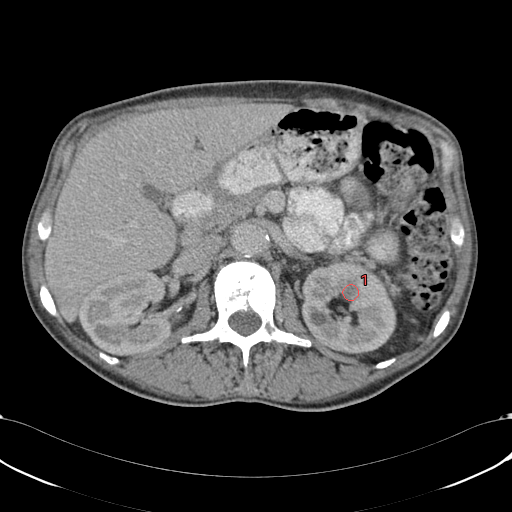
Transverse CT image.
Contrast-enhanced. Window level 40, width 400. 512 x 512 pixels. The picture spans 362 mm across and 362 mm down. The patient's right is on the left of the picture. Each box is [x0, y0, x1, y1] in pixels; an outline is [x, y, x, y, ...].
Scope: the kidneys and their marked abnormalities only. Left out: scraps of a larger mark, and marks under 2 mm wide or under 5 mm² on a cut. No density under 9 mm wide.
Right kidney tissue: outline [129, 270, 146, 270, 157, 276, 164, 285, 164, 298, 157, 305, 151, 303, 147, 309, 143, 311, 139, 321, 127, 324, 127, 327, 130, 329, 133, 329, 145, 320, 163, 319, 169, 323, 170, 335, 164, 343, 151, 350, 140, 354, 120, 356, 106, 353, 94, 344, 91, 337, 85, 331, 81, 324, 80, 303, 84, 295, 92, 287, 105, 279], at the level of its interpolar region. Left kidney tissue: outline [334, 263, 353, 265, 371, 272, 378, 278, 390, 298, 395, 311, 395, 328, 392, 335, 373, 352, 341, 352, 320, 343, 308, 329, 303, 317, 304, 297, 302, 286, 309, 276, 317, 268, 329, 267, 329, 265, 336, 264].
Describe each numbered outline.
1. The left kidney has a focal lesion of 9 x 9 mm, anterior part, attenuation near 45 HU, lower than the kidney tissue beside it (about 85 HU).
Marked but not outlined on the picture:
Left renal focal lesion, at [310, 311, 328, 326]; only its edge is cut here.